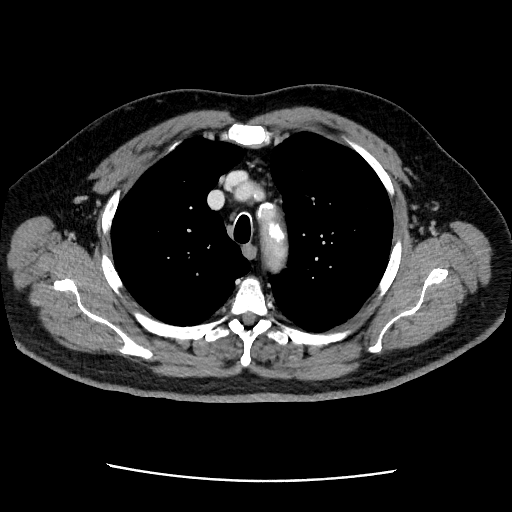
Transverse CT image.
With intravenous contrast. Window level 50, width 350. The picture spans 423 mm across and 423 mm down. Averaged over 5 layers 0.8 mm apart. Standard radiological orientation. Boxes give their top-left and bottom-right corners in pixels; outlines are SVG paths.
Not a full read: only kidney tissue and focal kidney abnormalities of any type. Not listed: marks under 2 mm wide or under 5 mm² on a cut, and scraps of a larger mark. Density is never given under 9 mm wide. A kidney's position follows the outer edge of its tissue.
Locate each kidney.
No kidney is on this slice, which lies roughly 21 cm above the level of the kidneys.
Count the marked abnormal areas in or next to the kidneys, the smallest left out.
None.